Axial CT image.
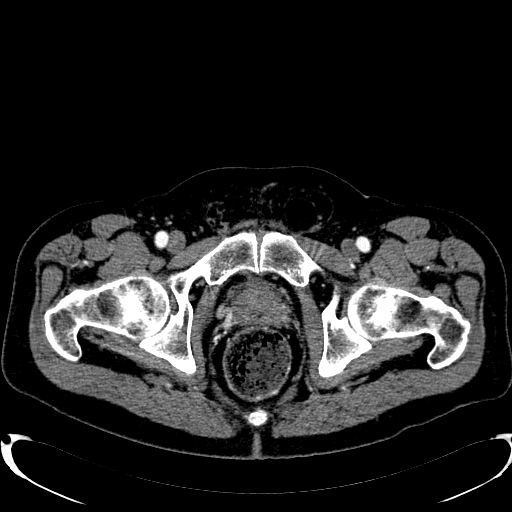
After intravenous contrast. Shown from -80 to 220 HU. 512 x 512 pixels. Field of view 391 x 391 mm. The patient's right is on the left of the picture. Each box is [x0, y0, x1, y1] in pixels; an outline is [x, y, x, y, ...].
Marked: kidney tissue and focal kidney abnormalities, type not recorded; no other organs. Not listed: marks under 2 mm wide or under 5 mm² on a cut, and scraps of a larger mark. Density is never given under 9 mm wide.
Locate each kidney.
The slice lies below the level of the kidney, by about 18 cm; no kidney tissue is cut.
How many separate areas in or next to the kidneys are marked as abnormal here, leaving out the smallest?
None.